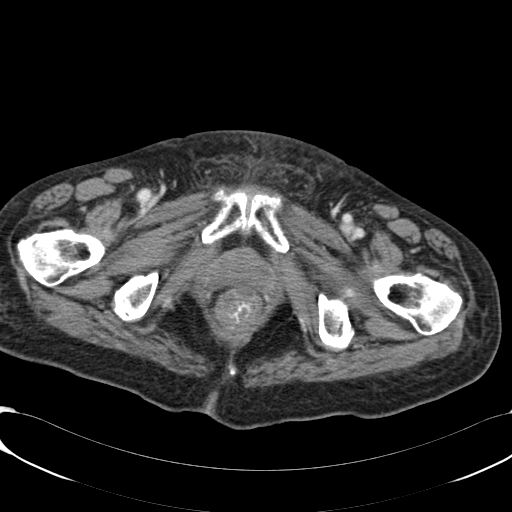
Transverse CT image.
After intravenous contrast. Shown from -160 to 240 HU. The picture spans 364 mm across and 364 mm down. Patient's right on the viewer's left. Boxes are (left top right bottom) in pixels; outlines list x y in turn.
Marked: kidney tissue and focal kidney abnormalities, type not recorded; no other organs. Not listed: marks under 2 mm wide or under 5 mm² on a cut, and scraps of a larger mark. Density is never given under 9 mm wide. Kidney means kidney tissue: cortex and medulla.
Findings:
No kidney is on this slice, which lies roughly 18 cm below the level of the kidneys.